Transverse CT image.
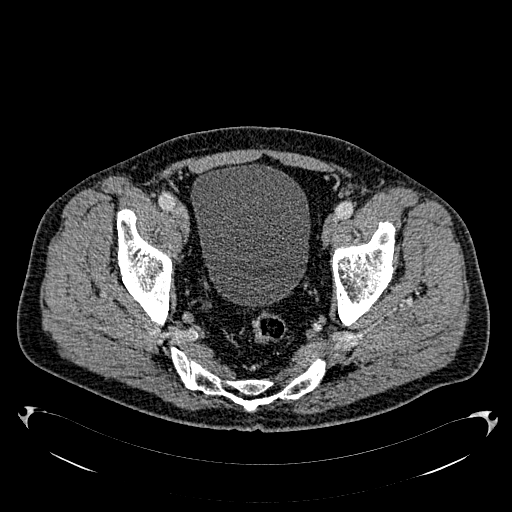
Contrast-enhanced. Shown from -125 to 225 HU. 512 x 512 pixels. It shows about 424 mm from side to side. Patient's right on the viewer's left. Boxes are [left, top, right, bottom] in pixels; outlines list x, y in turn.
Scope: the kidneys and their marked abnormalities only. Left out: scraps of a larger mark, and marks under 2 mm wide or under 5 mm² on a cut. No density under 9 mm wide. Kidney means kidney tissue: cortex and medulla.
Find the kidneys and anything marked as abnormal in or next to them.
The slice lies below the level of the kidney, by about 14 cm; no kidney tissue is cut.